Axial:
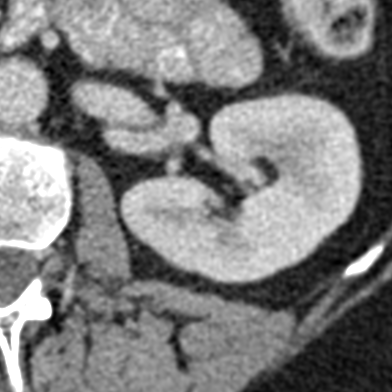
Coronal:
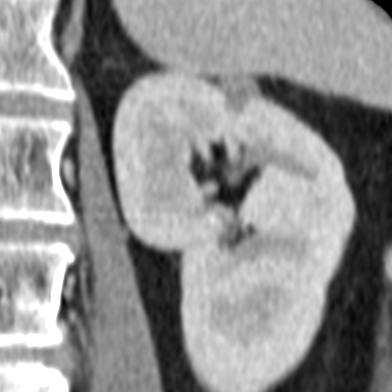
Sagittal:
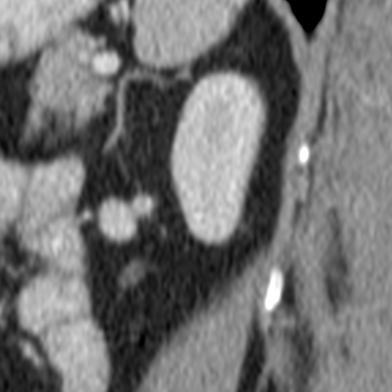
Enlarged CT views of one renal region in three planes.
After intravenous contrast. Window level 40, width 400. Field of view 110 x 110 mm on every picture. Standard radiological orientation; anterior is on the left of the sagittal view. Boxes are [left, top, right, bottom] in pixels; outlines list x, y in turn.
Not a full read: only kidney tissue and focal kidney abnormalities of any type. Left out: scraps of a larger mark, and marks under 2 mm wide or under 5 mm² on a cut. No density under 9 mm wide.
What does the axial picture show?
Left kidney [117, 89, 363, 288].
The left kidney shows no marked focal abnormality here.
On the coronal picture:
The left renal parenchyma is at [109, 70, 359, 391].
No focal abnormality is marked in the left kidney on this image.
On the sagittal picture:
The left renal parenchyma is at [167, 70, 266, 245].
The left kidney shows no marked focal abnormality here.